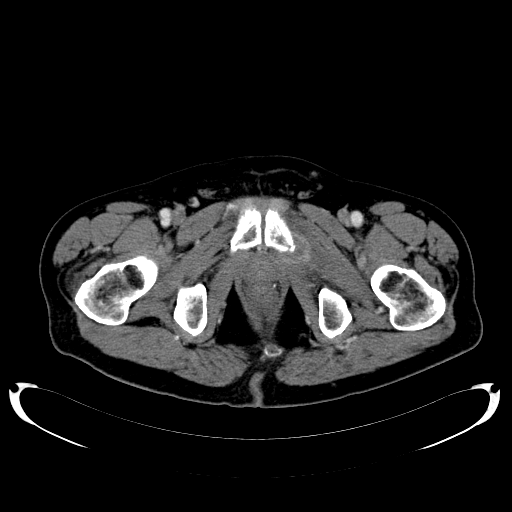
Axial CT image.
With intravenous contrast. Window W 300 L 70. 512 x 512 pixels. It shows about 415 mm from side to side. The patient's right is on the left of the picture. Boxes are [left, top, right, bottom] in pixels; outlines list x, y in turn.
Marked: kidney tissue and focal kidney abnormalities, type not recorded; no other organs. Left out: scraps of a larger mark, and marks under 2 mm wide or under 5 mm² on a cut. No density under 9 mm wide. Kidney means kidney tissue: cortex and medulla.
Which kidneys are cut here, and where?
This slice is roughly 21 cm below the level of the kidneys and shows no kidney.
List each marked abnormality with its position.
None.